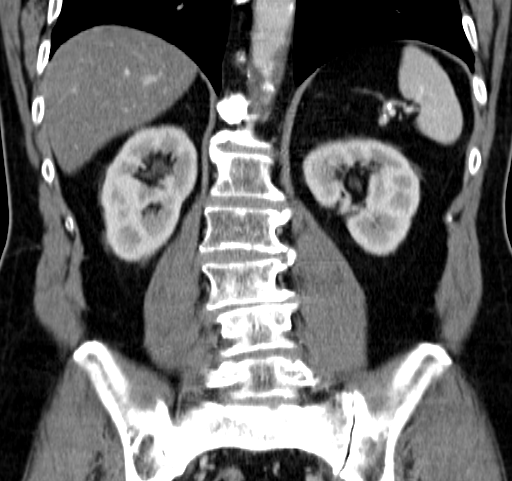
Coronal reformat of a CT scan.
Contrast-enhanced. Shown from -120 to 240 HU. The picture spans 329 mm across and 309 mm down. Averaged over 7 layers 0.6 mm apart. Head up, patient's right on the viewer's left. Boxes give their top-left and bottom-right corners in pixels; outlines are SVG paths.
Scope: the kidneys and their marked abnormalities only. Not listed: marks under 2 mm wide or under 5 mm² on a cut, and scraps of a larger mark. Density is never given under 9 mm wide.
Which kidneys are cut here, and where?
Right kidney tissue: outline M152 127H170L180 129L188 137L193 144L198 157L197 176L194 182L193 189L187 195L181 205L178 221L174 230L164 245L149 256L135 260L124 259L120 257L109 245L107 239L108 228L105 221L106 212L101 201L102 192L110 166L117 157L123 143L134 133Z. Left kidney tissue: outline M353 140H375L384 145L394 147L395 148L393 150L396 152H400L402 154L406 162L418 178L420 191L419 204L412 216L403 239L386 256L376 255L361 246L353 239L346 223L360 209L367 199L370 193V187L375 180L374 178L370 177V174L379 167L377 165H362L358 162H355L352 166L344 165L340 167L338 169V176L340 179L343 180L344 191L340 193L339 201L334 206L322 205L316 199V196L306 183L304 164L307 157L312 152L319 151V148L322 146H326L333 142L345 143Z.
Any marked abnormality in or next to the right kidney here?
None to list on this cut.
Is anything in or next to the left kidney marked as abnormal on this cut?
No. No focal abnormality is marked in the left kidney on this image.